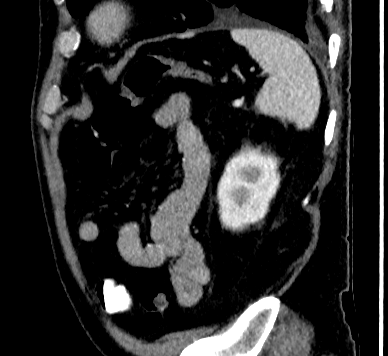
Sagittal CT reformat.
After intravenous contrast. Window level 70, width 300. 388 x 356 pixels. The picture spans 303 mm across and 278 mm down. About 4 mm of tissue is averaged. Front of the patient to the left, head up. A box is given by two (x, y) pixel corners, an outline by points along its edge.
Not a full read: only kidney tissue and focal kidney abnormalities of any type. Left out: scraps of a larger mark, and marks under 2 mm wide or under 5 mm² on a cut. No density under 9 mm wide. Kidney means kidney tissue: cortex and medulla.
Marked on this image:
Left kidney tissue: outline (247, 149) (259, 149) (263, 153) (272, 155) (278, 160) (280, 183) (278, 190) (270, 203) (269, 209) (265, 217) (261, 221) (254, 224) (250, 224) (240, 231) (232, 231) (223, 226) (221, 222) (219, 204) (217, 201) (217, 191) (221, 177) (229, 160) (239, 152).